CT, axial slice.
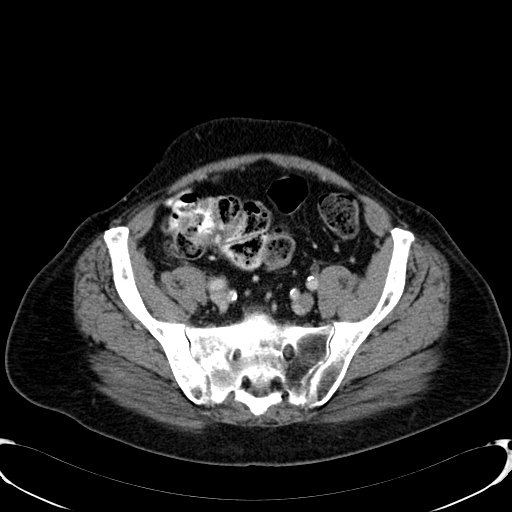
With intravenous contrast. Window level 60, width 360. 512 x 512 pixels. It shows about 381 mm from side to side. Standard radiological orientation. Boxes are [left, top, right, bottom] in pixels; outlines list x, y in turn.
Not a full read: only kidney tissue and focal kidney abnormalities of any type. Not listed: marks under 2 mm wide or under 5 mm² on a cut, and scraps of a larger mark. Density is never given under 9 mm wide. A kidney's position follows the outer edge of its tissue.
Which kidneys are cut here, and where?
No kidney is on this slice, which lies roughly 9 cm below the level of the kidneys.
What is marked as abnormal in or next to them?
None.